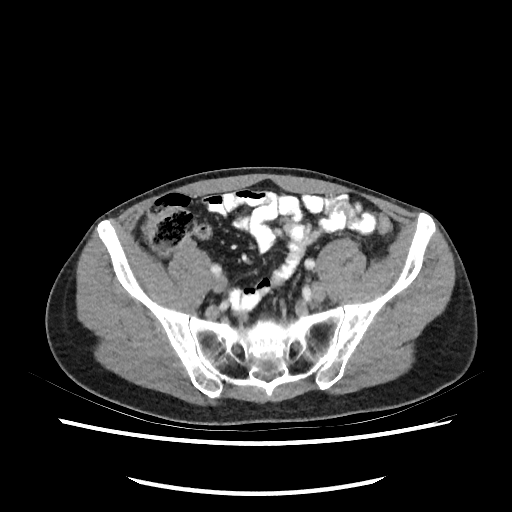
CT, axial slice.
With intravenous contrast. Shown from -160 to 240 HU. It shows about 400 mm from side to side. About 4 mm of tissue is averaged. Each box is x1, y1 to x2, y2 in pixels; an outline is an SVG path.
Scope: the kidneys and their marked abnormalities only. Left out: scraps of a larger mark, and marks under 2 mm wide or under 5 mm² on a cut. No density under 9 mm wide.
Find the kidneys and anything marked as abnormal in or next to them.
No kidney is on this slice, which lies about 10 cm below the level of the kidneys.